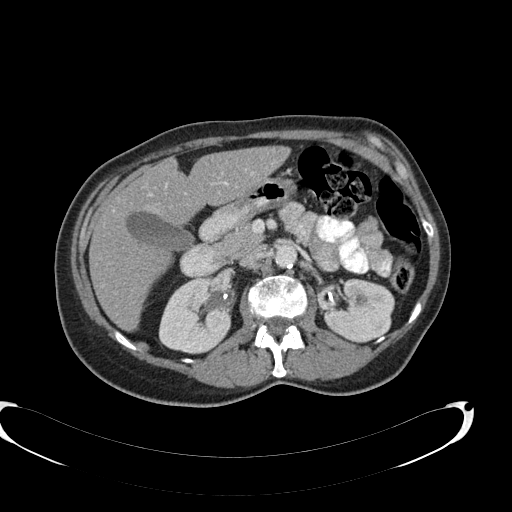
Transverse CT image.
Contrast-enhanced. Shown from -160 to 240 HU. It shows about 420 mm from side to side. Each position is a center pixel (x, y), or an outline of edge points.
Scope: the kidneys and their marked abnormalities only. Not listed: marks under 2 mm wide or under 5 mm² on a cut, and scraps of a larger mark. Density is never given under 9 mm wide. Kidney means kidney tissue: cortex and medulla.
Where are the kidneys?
Right kidney tissue: outline (204, 278) (208, 283) (208, 291) (202, 301) (196, 306) (199, 322) (201, 324) (204, 323) (211, 312) (223, 309) (228, 311) (230, 314) (231, 328) (226, 336) (217, 345) (208, 351) (203, 353) (188, 353) (175, 350) (162, 342) (159, 337) (160, 324) (166, 307) (172, 296) (183, 285) (197, 279), cut through its middle third. Left kidney tissue: outline (350, 279) (366, 280) (367, 282) (384, 286) (393, 295) (394, 311) (393, 315) (391, 316) (390, 329) (384, 335) (380, 336) (377, 339) (368, 341) (367, 343) (355, 343) (354, 341) (347, 340) (333, 332) (325, 323) (324, 315) (328, 311) (345, 311) (352, 306) (346, 300) (344, 294) (344, 283), cut through its middle third.
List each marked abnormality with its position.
No abnormality is recorded in either kidney on this cut.